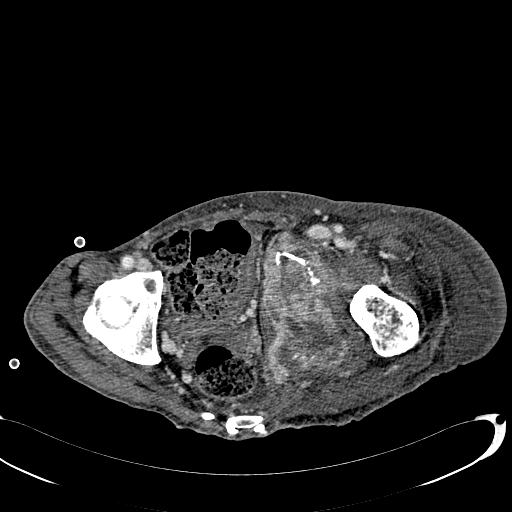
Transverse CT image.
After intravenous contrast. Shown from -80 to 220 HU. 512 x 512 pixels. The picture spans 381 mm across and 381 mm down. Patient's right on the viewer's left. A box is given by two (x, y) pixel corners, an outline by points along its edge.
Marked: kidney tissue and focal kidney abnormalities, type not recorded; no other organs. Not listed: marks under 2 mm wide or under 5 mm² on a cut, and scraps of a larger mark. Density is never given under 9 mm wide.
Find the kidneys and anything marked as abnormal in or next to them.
This slice is roughly 11 cm below the level of the kidney and shows no kidney.